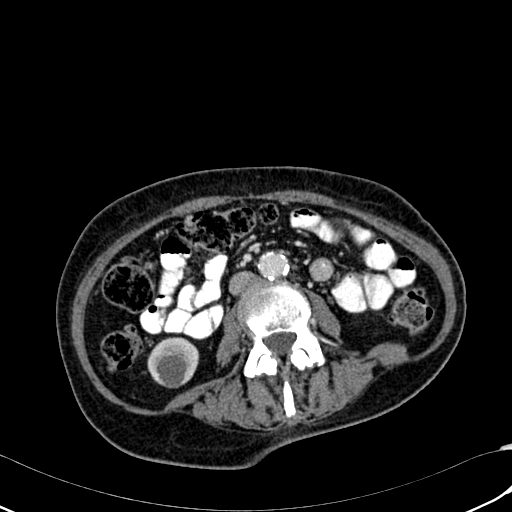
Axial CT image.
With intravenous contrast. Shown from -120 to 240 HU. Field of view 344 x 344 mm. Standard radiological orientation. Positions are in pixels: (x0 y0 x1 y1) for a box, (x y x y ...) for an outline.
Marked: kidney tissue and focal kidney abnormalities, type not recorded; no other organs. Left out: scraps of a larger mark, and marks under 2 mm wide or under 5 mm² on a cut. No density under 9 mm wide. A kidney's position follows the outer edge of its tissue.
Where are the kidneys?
Right kidney tissue: (146 336 200 390), cut through its lower pole. The left kidney is not seen on this cut.
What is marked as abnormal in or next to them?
Focal abnormality of the right kidney, 2.0 x 1.9 cm, outline (171 356 181 357 186 366 186 372 184 374 183 379 178 384 166 384 164 383 161 380 161 375 157 372 159 363 165 357 170 357); average density 20 HU, close to water in density.